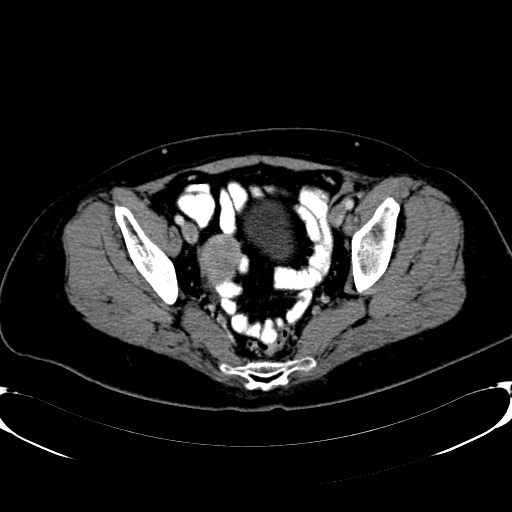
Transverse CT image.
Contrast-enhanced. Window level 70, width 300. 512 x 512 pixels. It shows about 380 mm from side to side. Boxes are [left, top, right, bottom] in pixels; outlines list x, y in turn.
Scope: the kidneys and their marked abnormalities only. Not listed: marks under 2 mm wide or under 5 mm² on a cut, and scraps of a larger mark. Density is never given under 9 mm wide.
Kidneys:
The slice lies below the level of the kidney, by about 11 cm; no kidney tissue is cut.